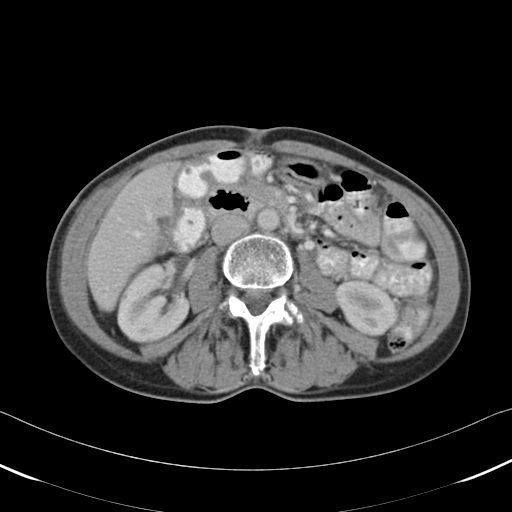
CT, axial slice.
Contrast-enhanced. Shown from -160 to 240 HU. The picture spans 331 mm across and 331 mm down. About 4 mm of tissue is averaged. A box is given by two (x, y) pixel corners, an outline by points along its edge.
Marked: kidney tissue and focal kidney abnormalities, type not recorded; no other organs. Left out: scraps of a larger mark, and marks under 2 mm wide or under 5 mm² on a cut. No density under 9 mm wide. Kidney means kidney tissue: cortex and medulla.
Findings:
Right kidney tissue: (116, 263)-(191, 344); the slice crosses its interpolar region. The left renal parenchyma is at (335, 278)-(398, 339), at the level of its lower pole.
The left kidney shows no marked lesion here.